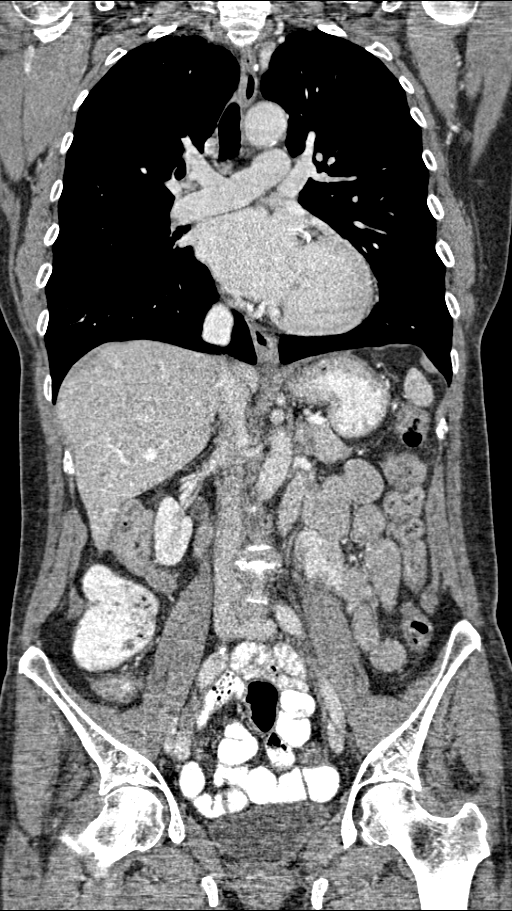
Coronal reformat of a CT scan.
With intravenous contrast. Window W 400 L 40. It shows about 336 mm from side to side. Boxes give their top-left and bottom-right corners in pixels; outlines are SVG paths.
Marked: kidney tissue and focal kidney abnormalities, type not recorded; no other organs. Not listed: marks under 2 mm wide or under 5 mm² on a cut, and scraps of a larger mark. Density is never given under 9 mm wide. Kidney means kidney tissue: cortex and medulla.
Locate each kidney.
Right kidney x1=151 y1=495 x2=194 y2=566. The left kidney is not seen on this cut.
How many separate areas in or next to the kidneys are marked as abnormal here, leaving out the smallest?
None.
No focal abnormality is recorded in the right kidney on this cut.